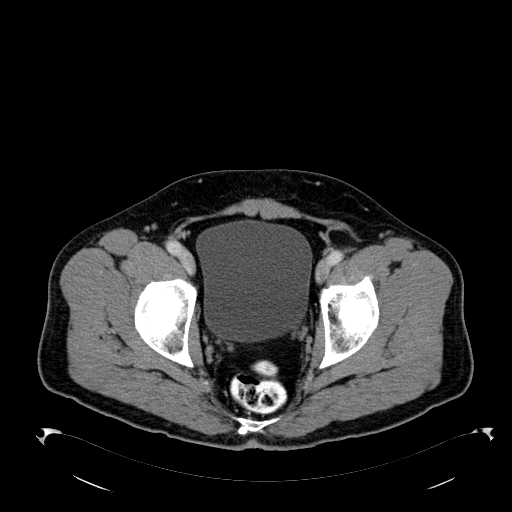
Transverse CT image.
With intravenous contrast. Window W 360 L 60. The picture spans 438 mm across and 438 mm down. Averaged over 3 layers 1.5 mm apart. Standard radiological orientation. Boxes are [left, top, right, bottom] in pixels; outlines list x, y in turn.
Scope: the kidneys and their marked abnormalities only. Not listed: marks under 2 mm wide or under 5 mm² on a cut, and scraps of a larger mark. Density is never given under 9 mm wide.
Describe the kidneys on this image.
This slice is roughly 14 cm below the level of the kidneys and shows no kidney.